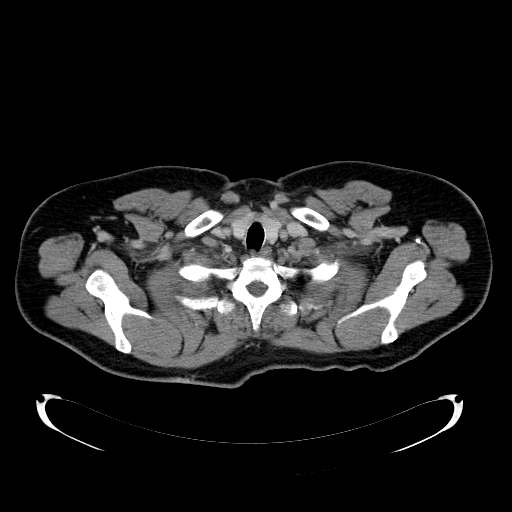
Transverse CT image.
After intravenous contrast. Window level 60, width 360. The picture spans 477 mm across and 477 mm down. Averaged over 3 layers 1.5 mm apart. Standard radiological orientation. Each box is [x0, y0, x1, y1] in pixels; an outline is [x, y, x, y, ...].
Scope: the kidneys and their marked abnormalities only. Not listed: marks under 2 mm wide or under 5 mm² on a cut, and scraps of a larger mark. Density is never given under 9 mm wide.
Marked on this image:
This slice is roughly 25 cm above the level of the kidneys and shows no kidney.